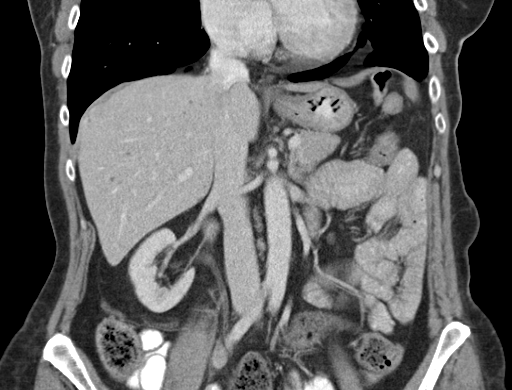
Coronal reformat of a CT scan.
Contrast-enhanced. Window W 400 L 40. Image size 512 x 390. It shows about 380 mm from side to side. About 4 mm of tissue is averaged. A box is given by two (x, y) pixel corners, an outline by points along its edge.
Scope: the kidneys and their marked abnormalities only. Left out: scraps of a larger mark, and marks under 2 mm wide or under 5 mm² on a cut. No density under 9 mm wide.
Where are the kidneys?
Right kidney tissue: outline (162, 229) (168, 229) (174, 234) (174, 241) (156, 257) (155, 261) (159, 273) (159, 277) (157, 278) (158, 281) (163, 286) (169, 288) (176, 283) (187, 271) (194, 270) (194, 278) (191, 282) (189, 289) (177, 305) (166, 312) (154, 312) (147, 308) (140, 301) (136, 294) (135, 286) (130, 275) (130, 262) (139, 246) (152, 234). The left kidney is not seen on this cut.
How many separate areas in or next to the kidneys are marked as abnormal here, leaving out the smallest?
None.
No lesion is recorded in the right kidney on this cut.